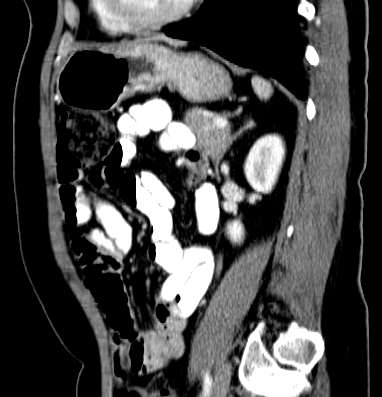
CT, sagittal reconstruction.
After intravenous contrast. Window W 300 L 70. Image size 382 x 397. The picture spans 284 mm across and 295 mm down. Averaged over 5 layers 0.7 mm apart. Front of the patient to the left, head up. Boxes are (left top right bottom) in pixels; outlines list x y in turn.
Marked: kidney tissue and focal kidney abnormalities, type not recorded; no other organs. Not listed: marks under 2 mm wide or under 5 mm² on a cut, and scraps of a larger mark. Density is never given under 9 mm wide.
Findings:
Left kidney tissue: in two parts, outline (232 220 239 220 243 225 245 230 245 237 240 244 234 244 226 237 225 226 228 222) and outline (266 134 277 134 281 137 284 142 285 157 275 187 270 193 261 193 253 189 249 185 245 177 244 164 248 153 254 143 260 137).
No focal abnormality is marked in the left kidney on this image.